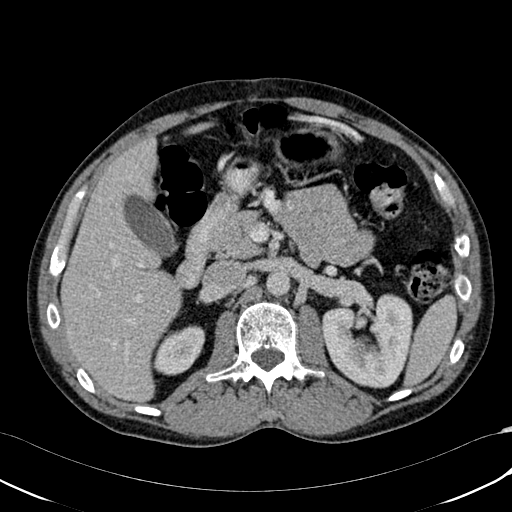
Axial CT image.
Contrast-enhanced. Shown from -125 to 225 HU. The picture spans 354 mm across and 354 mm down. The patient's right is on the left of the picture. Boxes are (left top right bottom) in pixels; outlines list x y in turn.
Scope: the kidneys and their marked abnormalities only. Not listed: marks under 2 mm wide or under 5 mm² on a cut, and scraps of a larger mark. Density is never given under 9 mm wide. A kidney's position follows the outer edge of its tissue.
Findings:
The right renal parenchyma is at (154 325 206 376), at the level of its upper pole. Left kidney tissue: (320 293 414 391).
No focal abnormality is marked in the right kidney on this image.